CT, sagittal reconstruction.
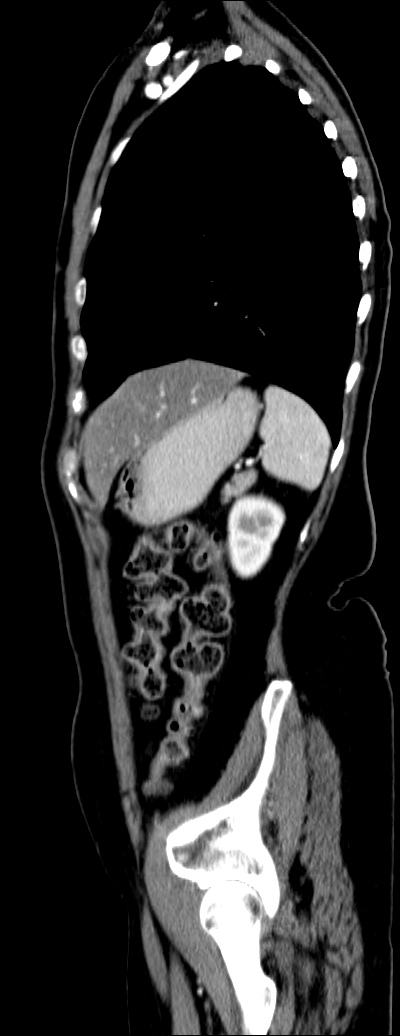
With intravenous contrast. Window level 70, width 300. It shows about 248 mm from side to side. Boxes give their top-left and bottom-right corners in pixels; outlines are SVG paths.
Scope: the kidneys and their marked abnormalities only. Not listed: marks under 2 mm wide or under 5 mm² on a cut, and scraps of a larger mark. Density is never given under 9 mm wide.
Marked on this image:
The left renal parenchyma is at x1=225 y1=495 x2=287 y2=580.
No focal abnormality is marked in the left kidney on this image.